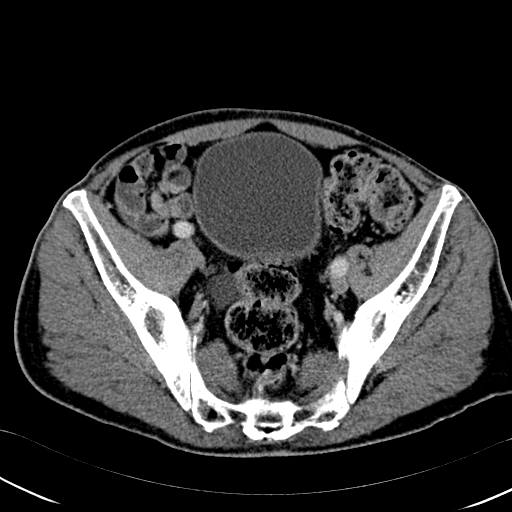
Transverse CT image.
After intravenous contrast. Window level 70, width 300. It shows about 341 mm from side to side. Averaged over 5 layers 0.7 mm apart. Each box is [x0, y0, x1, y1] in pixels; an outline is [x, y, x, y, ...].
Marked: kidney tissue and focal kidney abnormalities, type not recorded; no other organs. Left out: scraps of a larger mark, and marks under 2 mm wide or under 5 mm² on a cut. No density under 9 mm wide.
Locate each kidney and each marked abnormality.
The slice lies below the level of the kidneys, by roughly 12 cm; no kidney tissue is cut.